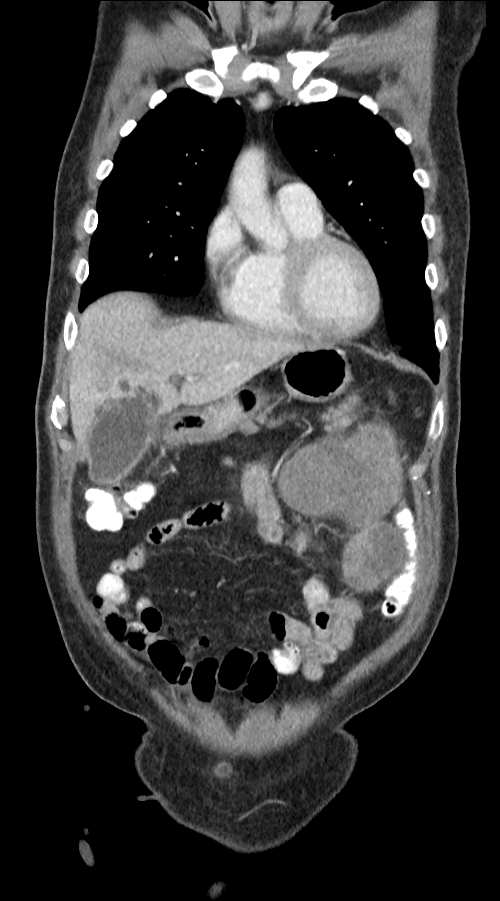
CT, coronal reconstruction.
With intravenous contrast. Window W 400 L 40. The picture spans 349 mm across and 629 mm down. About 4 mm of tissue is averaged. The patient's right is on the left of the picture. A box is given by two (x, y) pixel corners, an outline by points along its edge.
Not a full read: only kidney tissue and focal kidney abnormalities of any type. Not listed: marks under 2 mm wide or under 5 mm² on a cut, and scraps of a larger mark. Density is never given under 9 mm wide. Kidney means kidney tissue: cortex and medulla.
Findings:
No right kidney on this image. No left kidney tissue is outlined on this cut, only the abnormality.
| Finding and side | Description | Size on this cut | Attenuation | Position |
|---|---|---|---|---|
| abnormality, left kidney | - | 118 mm | attenuation near 55 HU | outline (369, 423) (380, 423) (385, 426) (386, 431) (397, 442) (399, 464) (401, 468) (402, 500) (397, 507) (391, 510) (385, 517) (385, 518) (389, 520) (396, 528) (401, 530) (402, 536) (407, 542) (405, 547) (409, 553) (401, 562) (399, 567) (400, 571) (395, 576) (386, 579) (383, 583) (372, 590) (362, 591) (356, 589) (351, 584) (349, 584) (347, 578) (343, 573) (344, 558) (347, 545) (352, 539) (353, 534) (360, 529) (350, 526) (353, 522) (346, 518) (333, 519) (323, 517) (311, 517) (293, 511) (281, 499) (281, 487) (278, 481) (278, 476) (280, 471) (301, 449) (305, 446) (313, 445) (325, 439) (328, 436) (330, 429) (338, 429) (338, 431) (343, 436) (348, 437) |